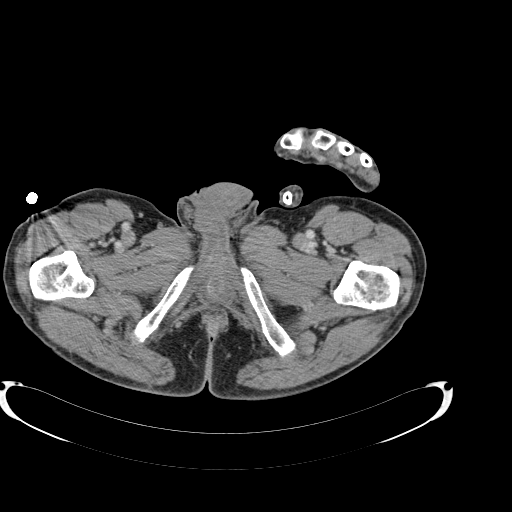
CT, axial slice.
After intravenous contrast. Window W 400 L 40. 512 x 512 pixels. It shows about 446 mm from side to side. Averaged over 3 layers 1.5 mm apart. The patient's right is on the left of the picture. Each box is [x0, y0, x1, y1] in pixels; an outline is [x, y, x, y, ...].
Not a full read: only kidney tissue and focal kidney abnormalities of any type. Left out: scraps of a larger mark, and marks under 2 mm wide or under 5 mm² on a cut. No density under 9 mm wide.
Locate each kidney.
This slice is about 23 cm below the level of the kidneys and shows no kidney.
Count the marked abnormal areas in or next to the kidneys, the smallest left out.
None.